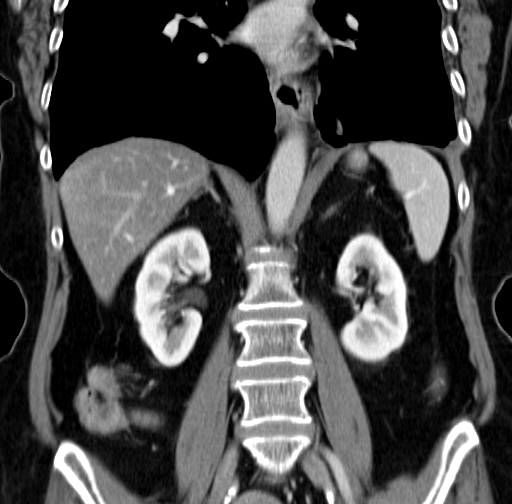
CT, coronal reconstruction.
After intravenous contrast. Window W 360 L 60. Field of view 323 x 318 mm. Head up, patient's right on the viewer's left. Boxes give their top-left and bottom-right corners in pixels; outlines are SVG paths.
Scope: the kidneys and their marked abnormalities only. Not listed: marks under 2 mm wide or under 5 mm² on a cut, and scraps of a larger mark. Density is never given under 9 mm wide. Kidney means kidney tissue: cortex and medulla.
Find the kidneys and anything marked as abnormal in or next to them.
Right kidney x1=134 y1=228 x2=212 y2=368. The left renal parenchyma is at x1=336 y1=231 x2=410 y2=363.
No focal abnormality is recorded in either kidney on this cut.